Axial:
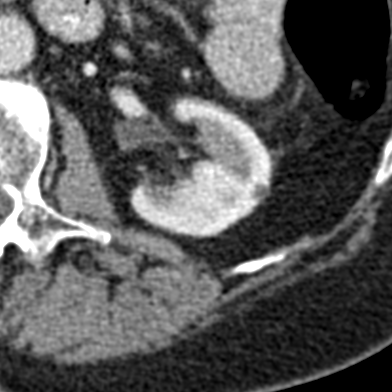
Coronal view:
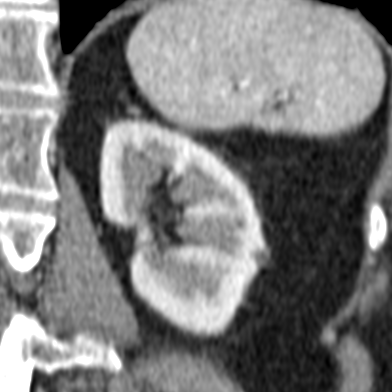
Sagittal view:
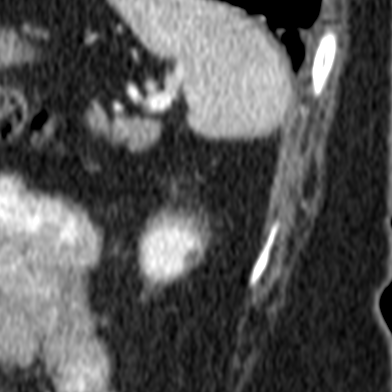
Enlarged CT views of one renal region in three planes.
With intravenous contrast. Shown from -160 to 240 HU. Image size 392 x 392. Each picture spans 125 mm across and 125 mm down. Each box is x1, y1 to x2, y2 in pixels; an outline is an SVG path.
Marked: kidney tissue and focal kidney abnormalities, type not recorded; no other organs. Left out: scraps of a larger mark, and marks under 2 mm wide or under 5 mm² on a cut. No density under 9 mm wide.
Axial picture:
Left kidney x1=127 y1=94 x2=277 y2=241; the slice crosses its mid portion.
| Finding and side | Description | Size on this cut | Attenuation | Position |
|---|---|---|---|---|
| lesion, left kidney | lateral part | 6 x 5 mm | - | x1=250 y1=182 x2=272 y2=203 |
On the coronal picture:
Left kidney x1=96 y1=110 x2=269 y2=335.
| Finding and side | Description | Size on this cut | Attenuation | Position |
|---|---|---|---|---|
| lesion, left kidney | lateral part | 6 x 6 mm | - | x1=251 y1=248 x2=272 y2=269 |
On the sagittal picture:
Left kidney tissue: x1=135 y1=215 x2=206 y2=288.
| Finding and side | Description | Size on this cut | Attenuation | Position |
|---|---|---|---|---|
| lesion, left kidney | posterior part | 6 x 6 mm | - | x1=180 y1=248 x2=203 y2=271 |
Axial x1=250 y1=182 x2=272 y2=203, coronal x1=251 y1=248 x2=272 y2=269 and sagittal x1=180 y1=248 x2=203 y2=271 show the same lesion: left kidney, lateral part, at the junction of the lower pole and mid portion, transverse 6 mm, AP 6 mm, craniocaudal 6 mm.